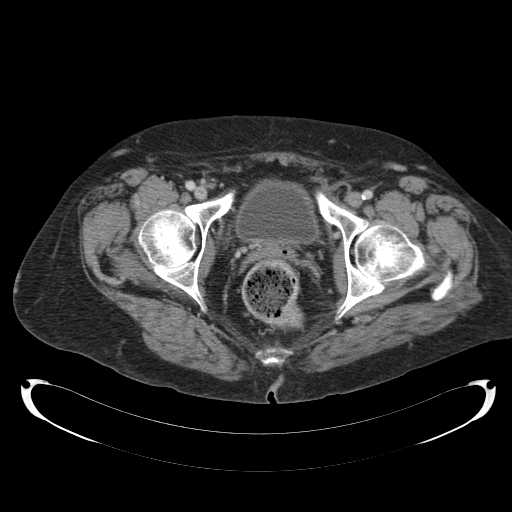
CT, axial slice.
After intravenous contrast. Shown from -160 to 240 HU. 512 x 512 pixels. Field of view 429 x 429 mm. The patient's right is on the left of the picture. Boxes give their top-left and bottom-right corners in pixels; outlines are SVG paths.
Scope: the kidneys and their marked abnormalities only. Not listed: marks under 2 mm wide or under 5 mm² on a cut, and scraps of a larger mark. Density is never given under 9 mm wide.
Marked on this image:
This slice is about 17 cm below the level of the kidney and shows no kidney.